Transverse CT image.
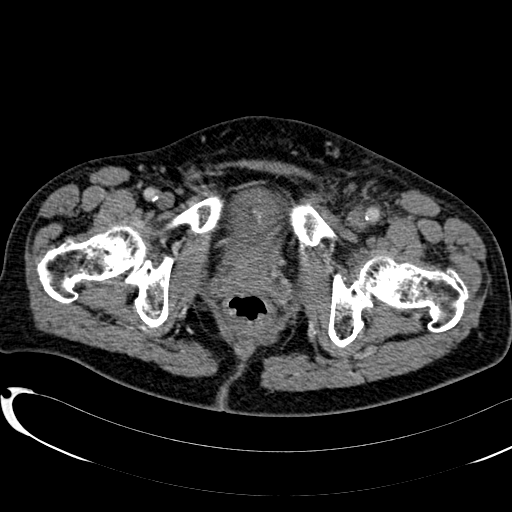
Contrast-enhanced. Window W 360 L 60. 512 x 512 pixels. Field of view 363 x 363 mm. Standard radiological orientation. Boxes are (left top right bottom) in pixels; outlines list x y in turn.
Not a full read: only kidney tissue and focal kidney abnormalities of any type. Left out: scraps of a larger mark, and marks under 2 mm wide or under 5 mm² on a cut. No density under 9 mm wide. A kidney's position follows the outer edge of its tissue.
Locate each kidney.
No kidney is on this slice, which lies about 14 cm below the level of the kidneys.
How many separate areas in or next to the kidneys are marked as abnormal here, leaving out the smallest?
None.